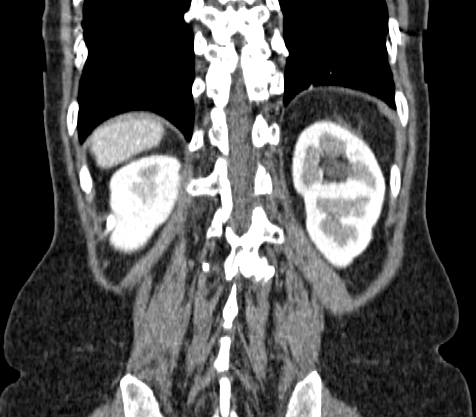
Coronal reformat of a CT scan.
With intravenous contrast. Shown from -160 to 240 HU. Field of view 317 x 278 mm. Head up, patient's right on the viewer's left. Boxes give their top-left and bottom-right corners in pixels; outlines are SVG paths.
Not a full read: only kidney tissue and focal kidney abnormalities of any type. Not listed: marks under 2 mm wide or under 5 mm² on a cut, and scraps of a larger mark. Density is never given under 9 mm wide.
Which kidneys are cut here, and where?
The right renal parenchyma is at x1=106 y1=153 x2=182 y2=252. Left kidney tissue: x1=291 y1=120 x2=387 y2=268.
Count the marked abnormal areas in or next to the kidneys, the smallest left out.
None.
No focal lesion is recorded in either kidney on this cut.